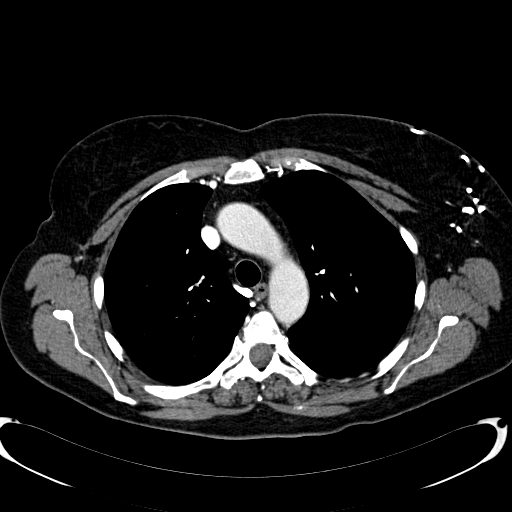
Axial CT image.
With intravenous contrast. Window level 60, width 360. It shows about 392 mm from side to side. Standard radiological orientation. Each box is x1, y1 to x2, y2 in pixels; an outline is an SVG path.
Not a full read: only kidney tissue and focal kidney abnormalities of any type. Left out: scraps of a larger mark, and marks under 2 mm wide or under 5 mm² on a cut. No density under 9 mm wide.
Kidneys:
This slice is roughly 21 cm above the level of the kidneys and shows no kidney.